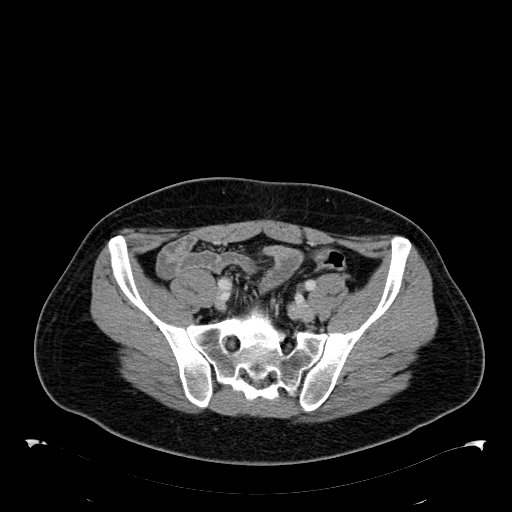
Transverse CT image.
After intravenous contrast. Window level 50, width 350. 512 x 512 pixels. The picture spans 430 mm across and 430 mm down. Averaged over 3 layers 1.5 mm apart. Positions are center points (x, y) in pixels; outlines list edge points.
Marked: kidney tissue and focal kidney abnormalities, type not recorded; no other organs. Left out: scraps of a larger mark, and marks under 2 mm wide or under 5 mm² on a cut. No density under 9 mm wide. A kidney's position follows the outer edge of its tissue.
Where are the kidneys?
No kidney is on this slice, which lies about 11 cm below the level of the kidneys.
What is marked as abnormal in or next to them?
None.